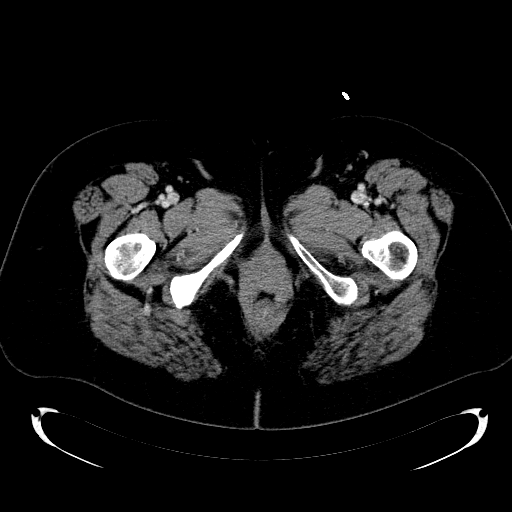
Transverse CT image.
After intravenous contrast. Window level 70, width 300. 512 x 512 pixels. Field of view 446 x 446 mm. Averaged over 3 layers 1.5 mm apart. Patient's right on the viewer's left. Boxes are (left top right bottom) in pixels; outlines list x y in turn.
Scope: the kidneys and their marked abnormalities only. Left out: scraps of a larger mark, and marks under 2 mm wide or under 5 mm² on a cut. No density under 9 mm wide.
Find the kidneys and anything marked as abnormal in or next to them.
The slice lies below the level of the kidneys, by roughly 20 cm; no kidney tissue is cut.